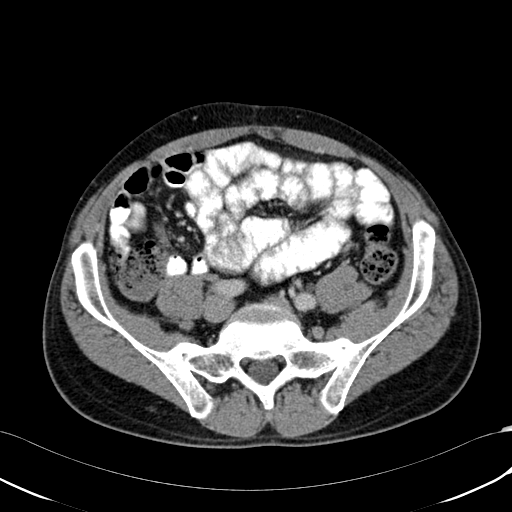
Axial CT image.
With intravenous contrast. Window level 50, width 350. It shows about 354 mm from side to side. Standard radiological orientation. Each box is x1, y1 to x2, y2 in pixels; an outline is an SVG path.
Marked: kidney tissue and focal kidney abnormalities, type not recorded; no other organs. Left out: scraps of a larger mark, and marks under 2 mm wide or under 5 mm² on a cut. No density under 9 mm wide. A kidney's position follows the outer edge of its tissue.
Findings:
The slice lies below the level of the kidneys, by about 6 cm; no kidney tissue is cut.